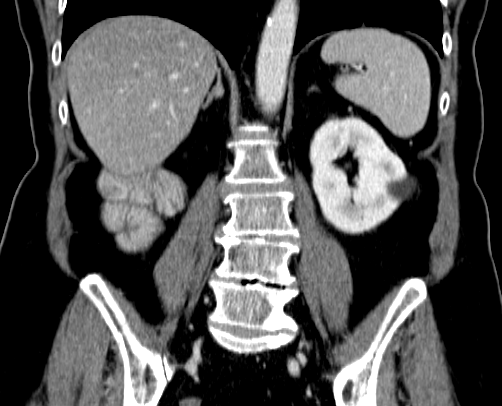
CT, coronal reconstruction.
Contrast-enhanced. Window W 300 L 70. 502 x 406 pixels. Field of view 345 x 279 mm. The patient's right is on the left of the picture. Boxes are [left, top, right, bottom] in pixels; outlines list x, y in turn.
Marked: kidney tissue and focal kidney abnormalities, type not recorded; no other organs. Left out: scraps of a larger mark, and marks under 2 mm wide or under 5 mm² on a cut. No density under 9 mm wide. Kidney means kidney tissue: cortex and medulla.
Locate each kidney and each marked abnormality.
The right renal fossa holds no kidney. Left kidney tissue: outline [330, 118, 362, 118, 365, 120, 377, 131, 385, 145, 395, 153, 402, 161, 406, 169, 407, 174, 404, 178, 391, 182, 387, 188, 390, 195, 399, 201, 399, 205, 382, 223, 369, 231, 350, 233, 333, 225, 328, 220, 323, 211, 313, 188, 313, 166, 310, 159, 310, 151, 319, 127].
| Finding | Site and notes | Size | Density | Location |
|---|---|---|---|---|
| focal abnormality, left kidney | lateral part | 21 x 15 mm | about 10 HU inside, hypodense to the adjacent parenchyma (175 HU) | [386, 175, 417, 203] |